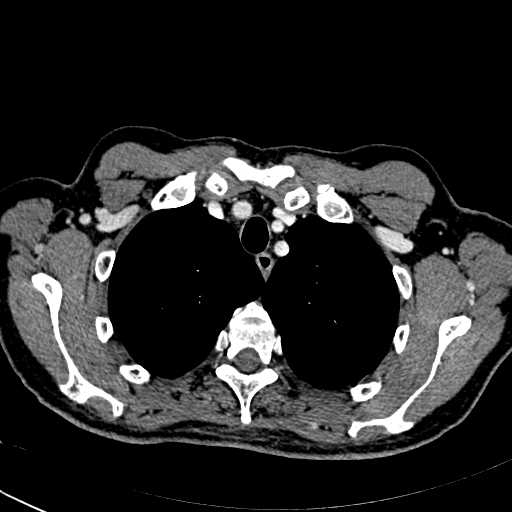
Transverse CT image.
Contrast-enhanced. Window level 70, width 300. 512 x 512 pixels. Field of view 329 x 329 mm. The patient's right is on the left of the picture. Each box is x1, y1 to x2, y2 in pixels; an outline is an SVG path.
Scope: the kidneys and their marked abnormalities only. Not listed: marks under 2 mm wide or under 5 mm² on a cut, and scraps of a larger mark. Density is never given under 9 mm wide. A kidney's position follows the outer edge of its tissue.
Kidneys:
The slice lies above the level of the kidney, by about 23 cm; no kidney tissue is cut.